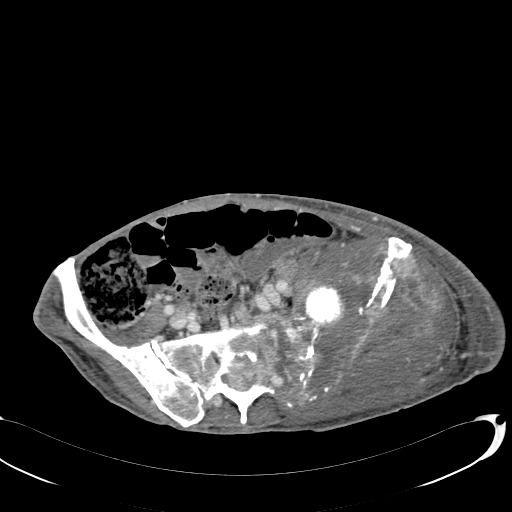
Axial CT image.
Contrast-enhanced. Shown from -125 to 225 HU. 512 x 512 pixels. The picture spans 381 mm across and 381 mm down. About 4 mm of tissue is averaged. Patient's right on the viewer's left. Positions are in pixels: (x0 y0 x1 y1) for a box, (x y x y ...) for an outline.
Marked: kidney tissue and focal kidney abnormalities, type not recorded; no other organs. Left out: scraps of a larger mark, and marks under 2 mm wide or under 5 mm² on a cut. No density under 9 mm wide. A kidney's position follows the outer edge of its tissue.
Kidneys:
This slice is about 4 cm below the level of the kidney and shows no kidney.